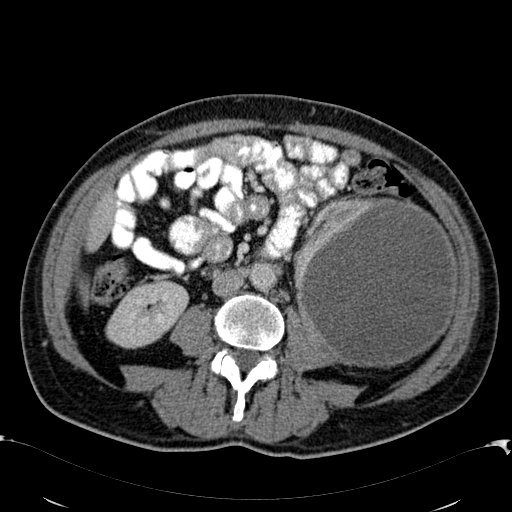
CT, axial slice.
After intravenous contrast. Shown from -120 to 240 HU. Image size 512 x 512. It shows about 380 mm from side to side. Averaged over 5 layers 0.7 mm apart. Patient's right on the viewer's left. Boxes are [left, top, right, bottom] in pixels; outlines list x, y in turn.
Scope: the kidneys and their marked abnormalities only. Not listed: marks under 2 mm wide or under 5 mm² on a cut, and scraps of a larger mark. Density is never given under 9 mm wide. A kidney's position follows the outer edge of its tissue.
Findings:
Right kidney tissue: [104, 280, 191, 349], at the level of its lower third. Left kidney tissue: outline [371, 197, 380, 198, 375, 201, 367, 210, 357, 218, 331, 236, 309, 259, 306, 267, 303, 284, 303, 304, 310, 323, 324, 341, 342, 358, 351, 364, 349, 365, 337, 362, 324, 356, 318, 351, 313, 344, 307, 333, 298, 305, 294, 290, 294, 274, 305, 236, 316, 217, 325, 208, 331, 205].
The left kidney has an abnormality of 127 by 114 mm, outline [381, 198, 394, 198, 416, 206, 426, 211, 441, 225, 452, 246, 453, 256, 456, 263, 456, 300, 454, 310, 448, 320, 443, 334, 438, 342, 431, 349, 411, 361, 396, 366, 364, 367, 353, 365, 341, 358, 324, 342, 312, 327, 308, 320, 303, 305, 303, 283, 306, 266, 309, 258, 330, 236, 356, 218, 366, 210, 374, 201]; attenuation near 15 HU, near water density.
The right kidney shows no marked abnormality here.